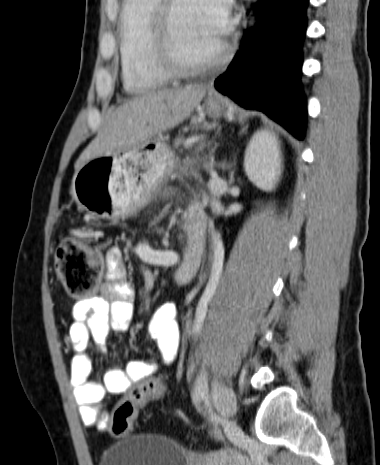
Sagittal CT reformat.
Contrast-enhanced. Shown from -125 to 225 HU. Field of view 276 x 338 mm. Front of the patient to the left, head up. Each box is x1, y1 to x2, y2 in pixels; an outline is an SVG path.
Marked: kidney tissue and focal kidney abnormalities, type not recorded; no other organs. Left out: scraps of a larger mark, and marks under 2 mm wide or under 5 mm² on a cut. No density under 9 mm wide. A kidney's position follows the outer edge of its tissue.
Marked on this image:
Left kidney tissue: outline M260 129H275L279 137L280 165L282 168L281 175L279 177L278 187L273 192H264L254 185L245 171L246 155L250 145L251 138Z.
No abnormality is recorded in the left kidney on this cut.